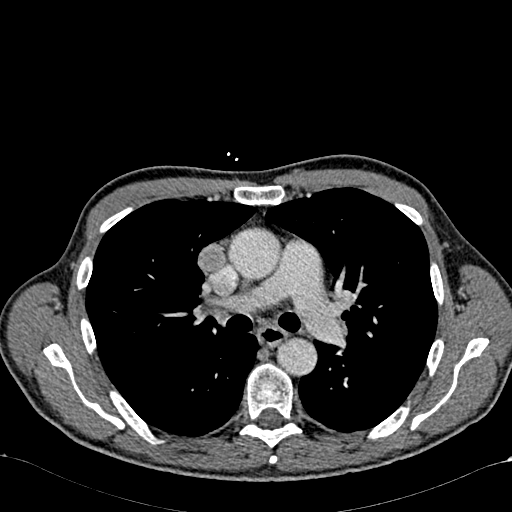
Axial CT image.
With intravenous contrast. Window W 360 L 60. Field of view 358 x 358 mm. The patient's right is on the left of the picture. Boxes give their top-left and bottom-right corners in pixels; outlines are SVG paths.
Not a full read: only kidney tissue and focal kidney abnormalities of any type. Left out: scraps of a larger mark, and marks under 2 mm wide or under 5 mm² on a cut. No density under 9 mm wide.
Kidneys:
No kidney is on this slice, which lies about 17 cm above the level of the kidney.